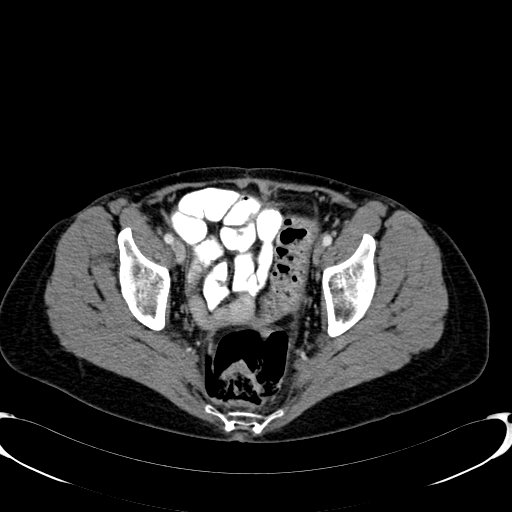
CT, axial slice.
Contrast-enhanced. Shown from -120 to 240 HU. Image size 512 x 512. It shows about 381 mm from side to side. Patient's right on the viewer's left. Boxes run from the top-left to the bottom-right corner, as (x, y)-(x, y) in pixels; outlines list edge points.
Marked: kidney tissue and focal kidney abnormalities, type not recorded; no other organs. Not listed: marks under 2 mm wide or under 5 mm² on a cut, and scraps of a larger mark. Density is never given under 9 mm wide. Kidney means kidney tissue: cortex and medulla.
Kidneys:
This slice is about 15 cm below the level of the kidneys and shows no kidney.